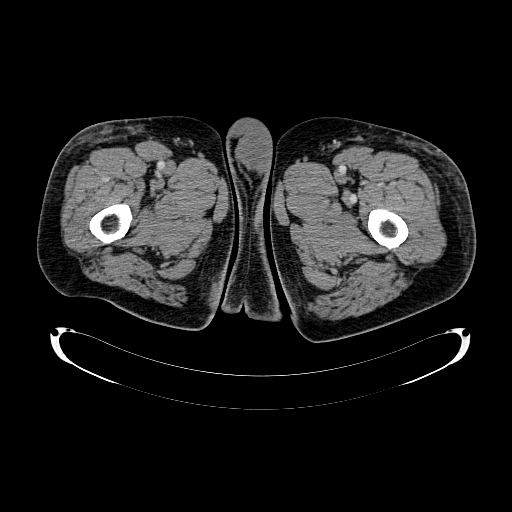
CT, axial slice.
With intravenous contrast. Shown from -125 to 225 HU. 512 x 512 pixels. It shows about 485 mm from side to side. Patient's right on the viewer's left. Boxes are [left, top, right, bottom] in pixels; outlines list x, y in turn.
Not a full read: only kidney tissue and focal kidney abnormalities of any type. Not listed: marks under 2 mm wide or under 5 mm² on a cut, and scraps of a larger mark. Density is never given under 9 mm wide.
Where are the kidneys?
This slice is about 25 cm below the level of the kidneys and shows no kidney.
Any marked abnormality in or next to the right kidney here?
No.
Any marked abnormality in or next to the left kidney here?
No.